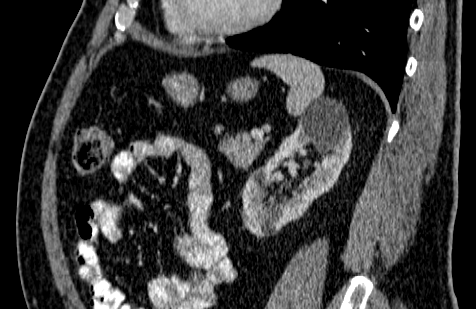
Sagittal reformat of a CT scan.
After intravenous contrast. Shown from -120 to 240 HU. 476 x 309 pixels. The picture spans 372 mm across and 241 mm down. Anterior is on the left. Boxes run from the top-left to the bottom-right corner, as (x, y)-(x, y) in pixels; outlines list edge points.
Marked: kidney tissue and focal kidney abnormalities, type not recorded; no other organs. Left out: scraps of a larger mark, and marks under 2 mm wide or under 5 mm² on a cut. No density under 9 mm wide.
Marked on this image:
Left kidney tissue: outline (300, 123) (303, 133) (314, 143) (306, 146) (292, 157) (284, 159) (282, 163) (275, 169) (273, 180) (266, 191) (264, 199) (264, 200) (267, 203) (275, 204) (278, 202) (282, 202) (304, 188) (305, 185) (309, 183) (309, 179) (313, 175) (316, 165) (320, 163) (326, 155) (330, 154) (327, 153) (328, 148) (344, 140) (349, 133) (349, 128) (352, 136) (352, 146) (349, 159) (340, 172) (340, 175) (335, 184) (315, 200) (309, 206) (305, 213) (296, 221) (290, 221) (277, 231) (275, 221) (283, 214) (283, 213) (280, 210) (276, 209) (269, 216) (269, 218) (272, 219) (274, 223) (270, 221) (261, 223) (260, 226) (263, 236) (255, 236) (244, 224) (243, 192) (246, 183) (249, 177) (253, 178) (253, 183) (259, 188) (262, 188) (267, 184) (264, 182) (265, 173) (263, 171) (259, 171) (258, 168) (264, 167) (273, 158) (286, 141) (289, 134) (295, 130).
16 x 12 mm focal abnormality of the left kidney, anterior part, at (250, 168)-(268, 189); attenuation near 0 HU, hypodense to the adjacent parenchyma (85 HU). Focal abnormality of the left kidney, lower pole, 16 x 13 mm, at (258, 220)-(278, 237); mean about 5 HU, darker than the nearby kidney tissue (about 90 HU). Focal abnormality of the left kidney, lower pole, 12 x 9 mm, at (267, 208)-(284, 222). 42 x 38 mm focal abnormality of the left kidney, posterior upper pole, outline (318, 96) (328, 96) (330, 98) (338, 100) (346, 109) (348, 117) (349, 134) (347, 138) (339, 144) (327, 150) (319, 150) (314, 143) (303, 134) (301, 124) (299, 121) (302, 112) (312, 102) (314, 102); attenuation near 5 HU, darker than the nearby kidney tissue (about 70 HU).
Impression: four marked focal abnormalities on this image; the largest, on the left, measures 42 x 38 mm.